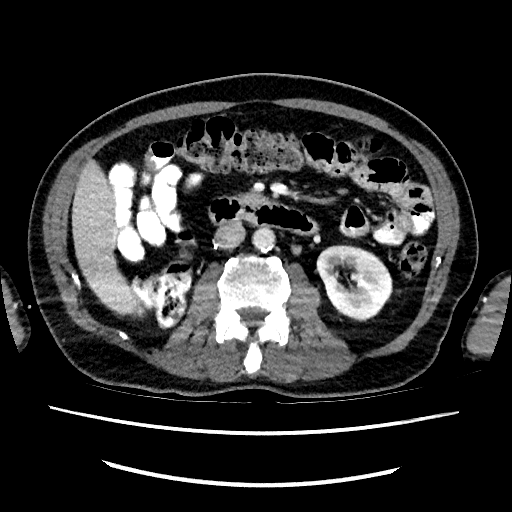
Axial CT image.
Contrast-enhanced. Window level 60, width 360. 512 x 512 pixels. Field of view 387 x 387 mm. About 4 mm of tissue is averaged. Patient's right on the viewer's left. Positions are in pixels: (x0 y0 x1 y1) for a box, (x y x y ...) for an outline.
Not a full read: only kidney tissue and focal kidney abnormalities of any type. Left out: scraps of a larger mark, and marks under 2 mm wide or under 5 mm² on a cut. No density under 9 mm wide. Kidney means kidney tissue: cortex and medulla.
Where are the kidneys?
The right kidney is absent. Left kidney tissue: outline (332 246 352 246 357 247 358 249 363 249 373 254 385 266 390 277 390 294 388 299 382 305 380 311 376 315 363 320 352 318 351 316 345 315 337 310 335 305 329 299 327 291 325 290 325 285 318 271 317 261 321 251), cut through its lower pole.
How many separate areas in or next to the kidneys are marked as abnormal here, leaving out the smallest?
None.
No focal lesion is recorded in the left kidney on this cut.